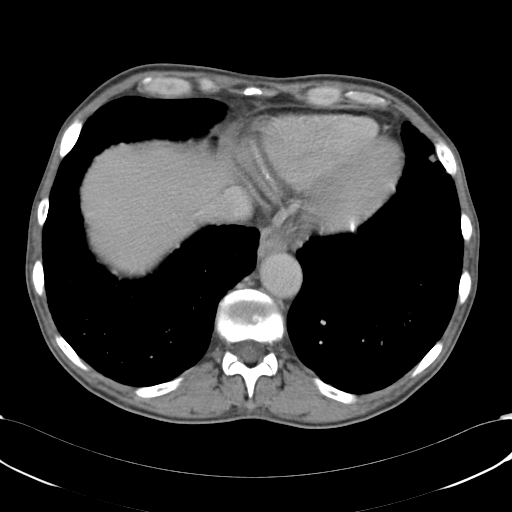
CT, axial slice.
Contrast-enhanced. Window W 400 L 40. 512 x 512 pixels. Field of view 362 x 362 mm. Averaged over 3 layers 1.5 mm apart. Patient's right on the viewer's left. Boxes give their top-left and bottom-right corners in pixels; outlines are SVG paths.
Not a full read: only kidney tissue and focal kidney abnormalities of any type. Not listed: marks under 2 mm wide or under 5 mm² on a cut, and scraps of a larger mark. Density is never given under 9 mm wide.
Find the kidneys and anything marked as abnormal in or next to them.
The slice lies above the level of the kidneys, by about 4 cm; no kidney tissue is cut.